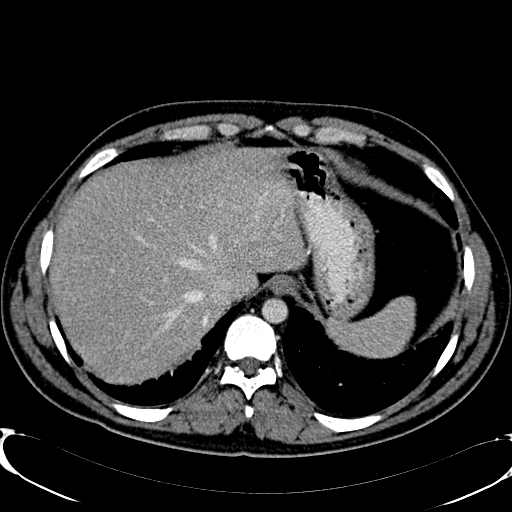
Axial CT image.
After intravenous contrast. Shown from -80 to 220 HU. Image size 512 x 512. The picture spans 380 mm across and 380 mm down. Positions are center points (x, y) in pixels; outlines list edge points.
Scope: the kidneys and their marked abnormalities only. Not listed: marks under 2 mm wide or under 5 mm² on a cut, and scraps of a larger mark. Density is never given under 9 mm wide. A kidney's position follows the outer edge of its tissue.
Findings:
No kidney is on this slice, which lies about 4 cm above the level of the kidneys.